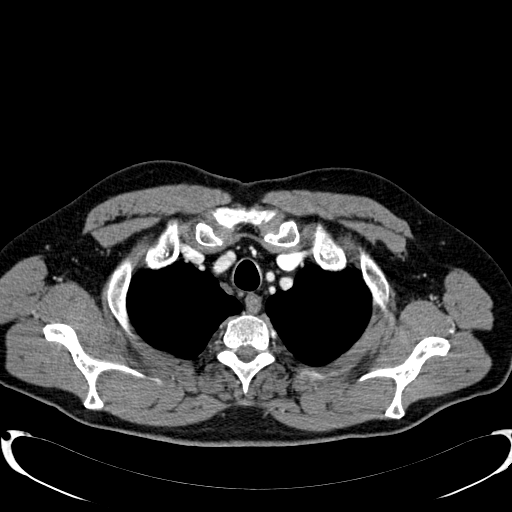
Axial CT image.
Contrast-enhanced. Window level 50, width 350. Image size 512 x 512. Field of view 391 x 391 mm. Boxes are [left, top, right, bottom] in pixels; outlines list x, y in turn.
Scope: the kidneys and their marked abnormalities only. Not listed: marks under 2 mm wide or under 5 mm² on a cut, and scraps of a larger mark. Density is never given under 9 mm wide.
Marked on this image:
No kidney is on this slice, which lies roughly 29 cm above the level of the kidney.